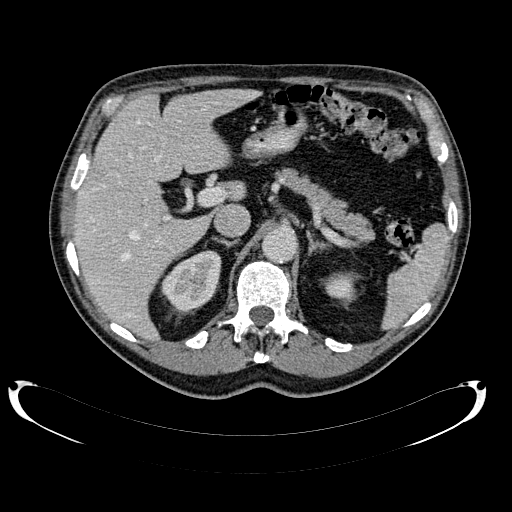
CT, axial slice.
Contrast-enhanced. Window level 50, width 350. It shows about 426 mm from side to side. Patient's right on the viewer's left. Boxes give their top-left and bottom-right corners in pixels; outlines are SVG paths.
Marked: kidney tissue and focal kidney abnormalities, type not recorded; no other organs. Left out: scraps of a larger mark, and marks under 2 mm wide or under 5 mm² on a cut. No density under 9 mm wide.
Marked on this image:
The right renal parenchyma is at x1=160 y1=249 x2=223 y2=312, cut through its upper third. Left kidney x1=325 y1=274 x2=359 y2=303.
No focal abnormality is marked in either kidney on this image.